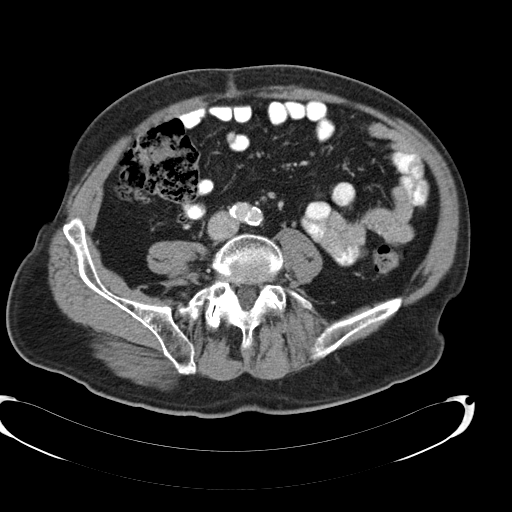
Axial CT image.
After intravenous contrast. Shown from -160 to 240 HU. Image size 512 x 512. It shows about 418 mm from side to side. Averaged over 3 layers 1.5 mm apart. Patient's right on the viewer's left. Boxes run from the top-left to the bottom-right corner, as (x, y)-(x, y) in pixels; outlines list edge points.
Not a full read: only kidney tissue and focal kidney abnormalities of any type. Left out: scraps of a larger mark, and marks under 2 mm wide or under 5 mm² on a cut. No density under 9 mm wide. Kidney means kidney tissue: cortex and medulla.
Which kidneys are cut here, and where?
No kidney is on this slice, which lies about 3 cm below the level of the kidneys.
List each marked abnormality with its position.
None.